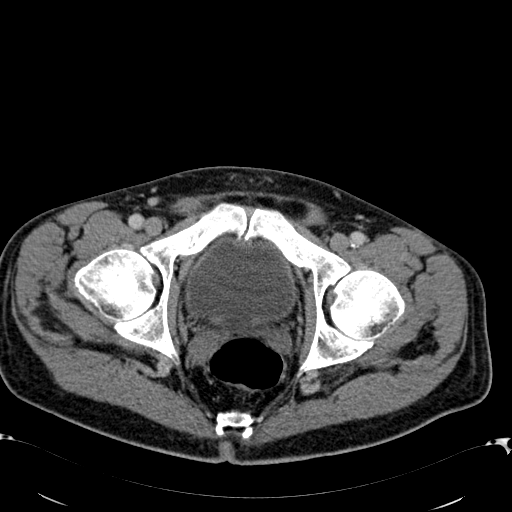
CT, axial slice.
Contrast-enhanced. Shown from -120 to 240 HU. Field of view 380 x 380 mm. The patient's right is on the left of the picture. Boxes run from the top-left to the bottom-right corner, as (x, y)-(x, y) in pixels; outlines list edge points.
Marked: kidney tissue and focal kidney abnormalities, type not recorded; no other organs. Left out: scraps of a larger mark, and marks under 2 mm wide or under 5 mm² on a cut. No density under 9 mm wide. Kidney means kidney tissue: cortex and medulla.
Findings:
This slice is about 10 cm below the level of the kidneys and shows no kidney.